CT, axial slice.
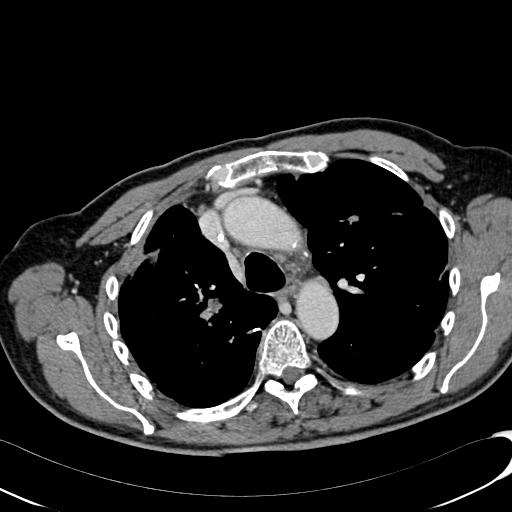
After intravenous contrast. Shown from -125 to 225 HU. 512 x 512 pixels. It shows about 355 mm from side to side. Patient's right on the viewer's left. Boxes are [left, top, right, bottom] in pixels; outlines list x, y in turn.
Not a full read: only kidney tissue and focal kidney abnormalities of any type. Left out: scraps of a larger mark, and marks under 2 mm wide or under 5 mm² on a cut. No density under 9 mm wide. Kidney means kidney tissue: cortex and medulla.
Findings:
No kidney is on this slice, which lies roughly 18 cm above the level of the kidneys.